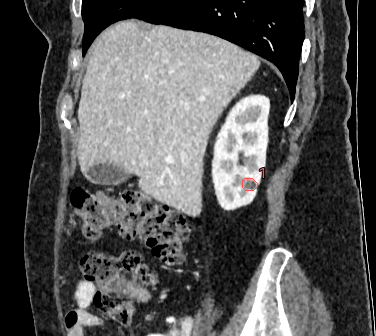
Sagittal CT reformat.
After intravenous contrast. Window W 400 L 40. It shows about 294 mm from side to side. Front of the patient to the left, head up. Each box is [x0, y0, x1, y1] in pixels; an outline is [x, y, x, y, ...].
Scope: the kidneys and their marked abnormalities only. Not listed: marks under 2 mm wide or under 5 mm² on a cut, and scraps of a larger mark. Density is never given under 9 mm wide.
Right kidney tissue: [210, 94, 272, 212].
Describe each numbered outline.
1. Lesion of the right kidney, posterior lower third, 10 x 8 mm.